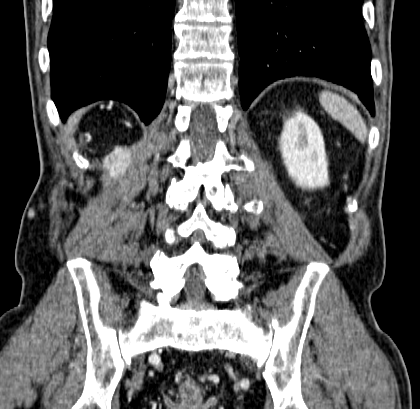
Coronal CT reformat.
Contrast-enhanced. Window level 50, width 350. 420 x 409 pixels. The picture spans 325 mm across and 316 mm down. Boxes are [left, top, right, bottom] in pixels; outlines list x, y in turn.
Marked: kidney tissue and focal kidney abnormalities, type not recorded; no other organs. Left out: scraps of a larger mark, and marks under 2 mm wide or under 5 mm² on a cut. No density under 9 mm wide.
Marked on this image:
The right kidney is not seen on this cut. Left kidney tissue: outline [296, 111, 302, 111, 310, 116, 317, 124, 324, 138, 327, 157, 327, 169, 329, 171, 329, 182, 326, 186, 318, 186, 316, 188, 312, 188, 310, 186, 299, 186, 290, 175, 289, 170, 286, 167, 285, 161, 282, 157, 282, 128, 285, 122].
The left kidney shows no marked lesion here.